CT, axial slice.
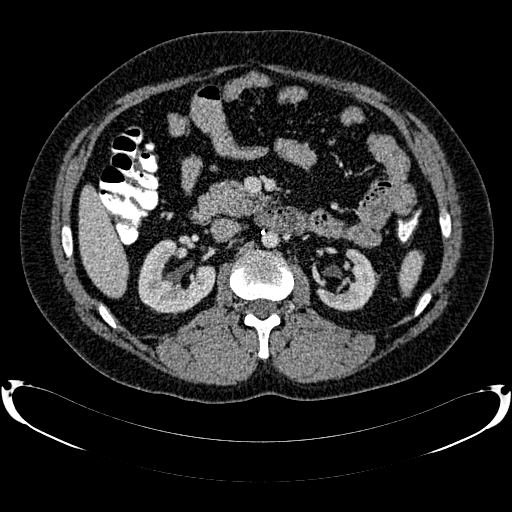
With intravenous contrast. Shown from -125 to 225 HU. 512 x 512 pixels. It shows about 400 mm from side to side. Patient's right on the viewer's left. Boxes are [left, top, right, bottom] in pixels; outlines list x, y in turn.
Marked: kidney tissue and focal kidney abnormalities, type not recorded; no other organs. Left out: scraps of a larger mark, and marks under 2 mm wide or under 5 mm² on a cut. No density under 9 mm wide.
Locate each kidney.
The right renal parenchyma is at [138, 239, 217, 315], at the level of its interpolar region. The left renal parenchyma is at [315, 247, 378, 313], at the level of its interpolar region.
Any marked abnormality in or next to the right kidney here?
No. The right kidney shows no marked focal abnormality here.
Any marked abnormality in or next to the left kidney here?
No. No focal abnormality is marked in the left kidney on this image.